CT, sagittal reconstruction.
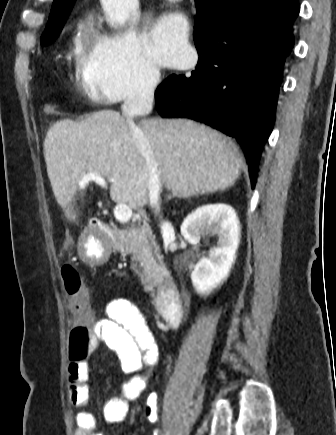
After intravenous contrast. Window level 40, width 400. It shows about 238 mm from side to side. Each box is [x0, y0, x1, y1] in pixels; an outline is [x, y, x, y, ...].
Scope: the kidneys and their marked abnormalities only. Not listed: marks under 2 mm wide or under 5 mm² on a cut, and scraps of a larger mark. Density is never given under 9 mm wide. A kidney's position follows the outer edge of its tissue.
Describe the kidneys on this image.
The right renal parenchyma is at [179, 202, 243, 294].
The right kidney shows no marked focal abnormality here.